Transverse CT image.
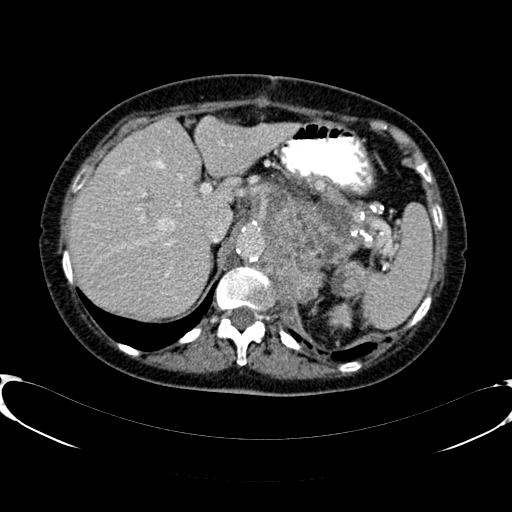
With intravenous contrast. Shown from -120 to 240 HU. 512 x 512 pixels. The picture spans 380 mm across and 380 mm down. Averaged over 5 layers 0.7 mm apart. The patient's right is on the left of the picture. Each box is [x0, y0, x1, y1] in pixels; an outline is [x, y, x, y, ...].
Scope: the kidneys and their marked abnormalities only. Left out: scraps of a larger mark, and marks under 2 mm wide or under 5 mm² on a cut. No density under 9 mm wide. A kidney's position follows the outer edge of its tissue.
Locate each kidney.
No kidney is on this slice, which lies about 4 cm above the level of the kidney.
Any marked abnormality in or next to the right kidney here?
No.
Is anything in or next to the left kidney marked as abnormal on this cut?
No.